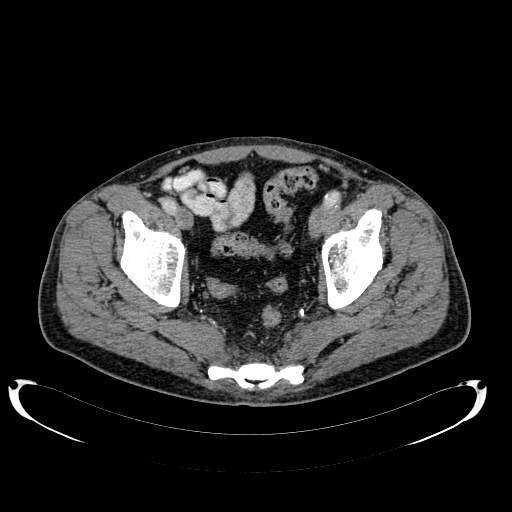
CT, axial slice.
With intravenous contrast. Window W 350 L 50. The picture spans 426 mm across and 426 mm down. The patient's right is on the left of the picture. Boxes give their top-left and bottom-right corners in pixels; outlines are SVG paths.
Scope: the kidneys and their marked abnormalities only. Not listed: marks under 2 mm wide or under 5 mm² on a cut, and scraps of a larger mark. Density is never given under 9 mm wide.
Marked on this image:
This slice is about 12 cm below the level of the kidneys and shows no kidney.